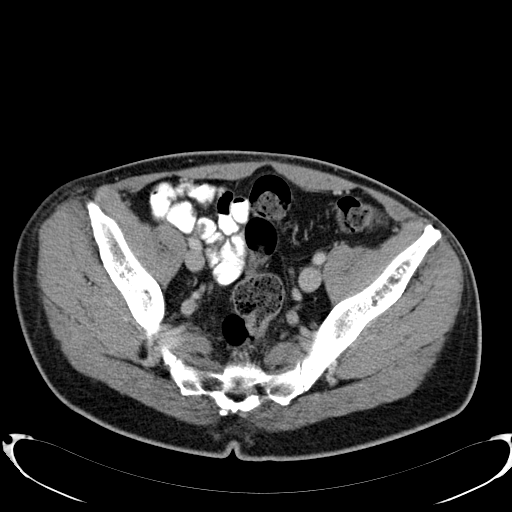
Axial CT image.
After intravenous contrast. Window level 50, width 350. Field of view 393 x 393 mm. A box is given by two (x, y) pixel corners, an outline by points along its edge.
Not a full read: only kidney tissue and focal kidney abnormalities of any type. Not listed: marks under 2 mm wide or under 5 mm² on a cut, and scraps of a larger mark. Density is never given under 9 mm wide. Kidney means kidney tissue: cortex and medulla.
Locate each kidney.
No kidney is on this slice, which lies about 11 cm below the level of the kidneys.
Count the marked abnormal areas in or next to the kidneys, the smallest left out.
None.